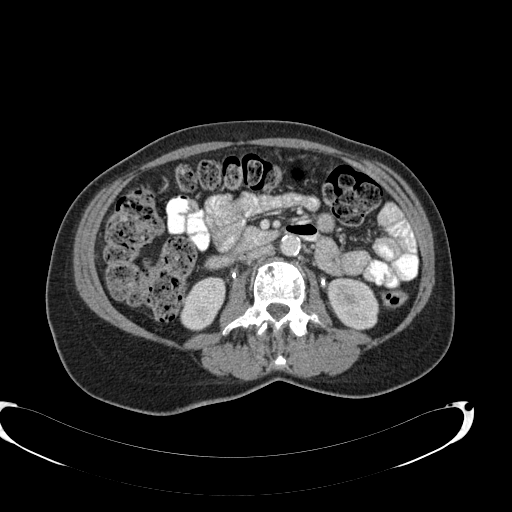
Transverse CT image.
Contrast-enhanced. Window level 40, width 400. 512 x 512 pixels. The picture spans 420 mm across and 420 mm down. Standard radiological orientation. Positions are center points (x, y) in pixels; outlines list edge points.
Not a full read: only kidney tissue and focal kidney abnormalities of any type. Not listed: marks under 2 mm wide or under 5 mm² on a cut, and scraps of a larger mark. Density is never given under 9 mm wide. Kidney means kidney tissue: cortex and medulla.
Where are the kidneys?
Right kidney tissue: outline (206, 278) (221, 279) (224, 285) (226, 286) (226, 294) (224, 295) (221, 308) (219, 309) (212, 323) (205, 329) (191, 330) (185, 327) (182, 321) (182, 311) (184, 309) (185, 301) (191, 289) (194, 287) (195, 284); the slice crosses its lower pole. Left kidney tissue: outline (335, 279) (358, 280) (359, 282) (366, 284) (372, 289) (379, 305) (378, 321) (374, 327) (366, 330) (352, 329) (347, 327) (336, 317) (332, 307) (330, 306) (328, 291) (330, 283), cut through its lower pole.
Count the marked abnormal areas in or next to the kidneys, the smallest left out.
None.
No lesion is recorded in either kidney on this cut.